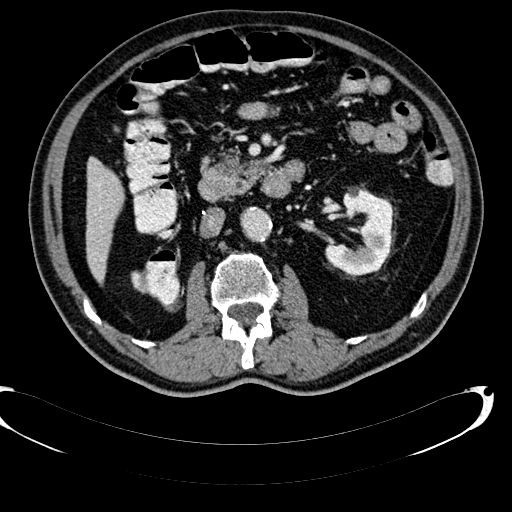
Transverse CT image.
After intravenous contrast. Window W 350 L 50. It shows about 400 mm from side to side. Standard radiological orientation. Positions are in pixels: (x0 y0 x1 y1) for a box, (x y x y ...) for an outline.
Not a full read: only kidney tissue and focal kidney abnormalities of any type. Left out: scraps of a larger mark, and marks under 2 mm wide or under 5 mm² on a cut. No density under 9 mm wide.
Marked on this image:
There is no right kidney. Left kidney tissue: (324 185 395 277), cut through its middle third.
0.8 x 0.7 cm abnormality of the left kidney, anterior part, at (347 186 359 198).